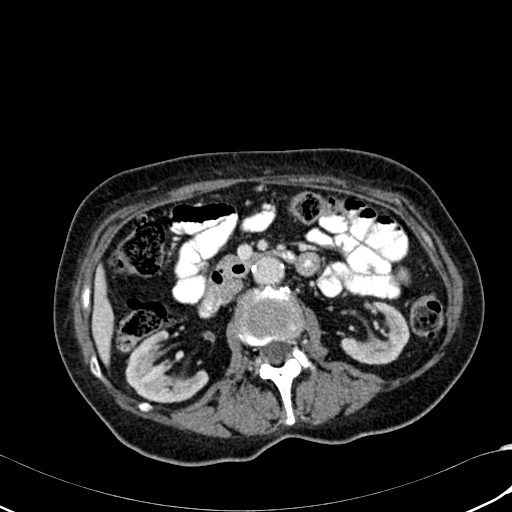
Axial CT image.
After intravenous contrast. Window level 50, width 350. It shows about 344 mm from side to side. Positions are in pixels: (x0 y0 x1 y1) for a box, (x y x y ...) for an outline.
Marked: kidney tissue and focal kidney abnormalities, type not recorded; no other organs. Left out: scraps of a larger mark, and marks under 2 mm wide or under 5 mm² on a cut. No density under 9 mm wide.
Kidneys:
The right renal parenchyma is at (124 329 210 405), at the level of its interpolar region. Left kidney tissue: (340 300 411 366).
No focal abnormality is marked in either kidney on this image.